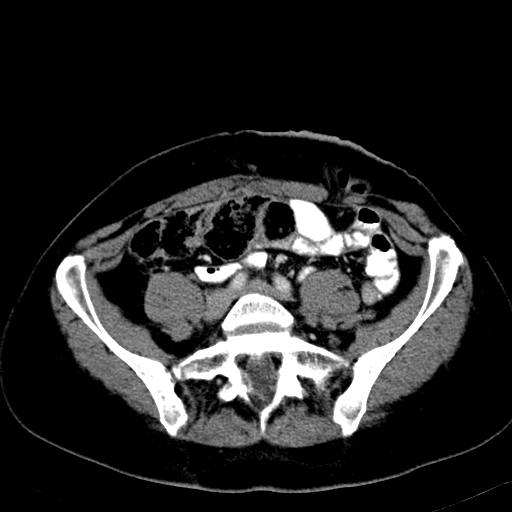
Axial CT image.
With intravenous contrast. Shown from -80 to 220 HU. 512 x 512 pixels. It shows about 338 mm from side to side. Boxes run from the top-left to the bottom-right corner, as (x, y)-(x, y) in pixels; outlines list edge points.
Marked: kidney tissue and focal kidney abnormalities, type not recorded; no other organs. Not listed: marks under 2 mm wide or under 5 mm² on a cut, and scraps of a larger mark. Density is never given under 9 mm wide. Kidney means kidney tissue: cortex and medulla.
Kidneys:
This slice is roughly 5 cm below the level of the kidneys and shows no kidney.